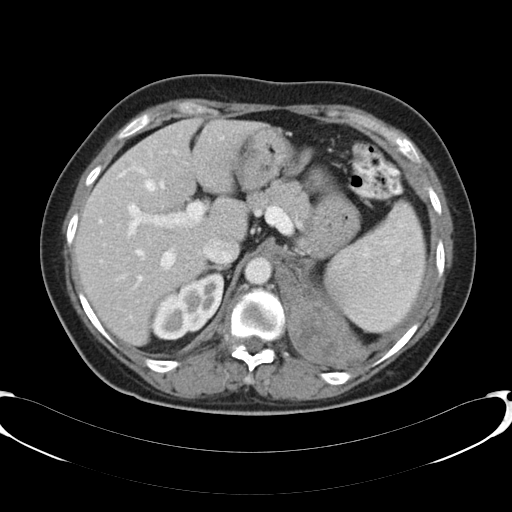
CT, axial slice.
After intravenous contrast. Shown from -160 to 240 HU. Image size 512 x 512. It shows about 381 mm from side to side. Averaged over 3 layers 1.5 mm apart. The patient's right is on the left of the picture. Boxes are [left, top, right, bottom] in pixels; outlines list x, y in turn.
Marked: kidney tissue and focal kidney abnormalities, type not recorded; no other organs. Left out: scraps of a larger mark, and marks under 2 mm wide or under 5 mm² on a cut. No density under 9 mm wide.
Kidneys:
Right kidney tissue: outline [208, 275, 219, 275, 222, 277, 223, 295, 218, 309, 206, 325, 195, 332, 187, 331, 182, 337, 175, 340, 162, 339, 156, 335, 154, 332, 155, 309, 173, 293, 178, 294, 181, 289, 186, 285, 194, 281, 196, 282]; the slice crosses its upper pole. No left kidney on this image.
No focal abnormality is marked in the right kidney on this image.